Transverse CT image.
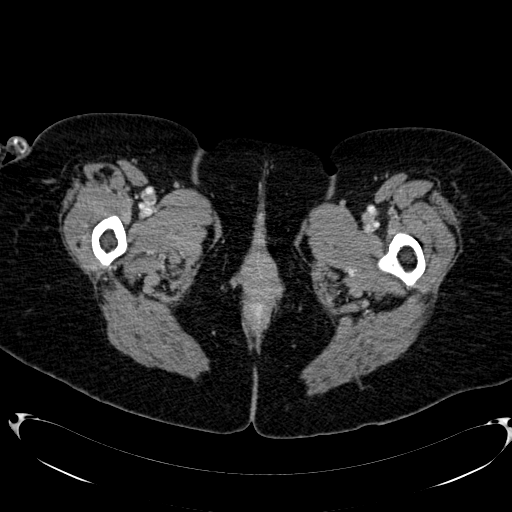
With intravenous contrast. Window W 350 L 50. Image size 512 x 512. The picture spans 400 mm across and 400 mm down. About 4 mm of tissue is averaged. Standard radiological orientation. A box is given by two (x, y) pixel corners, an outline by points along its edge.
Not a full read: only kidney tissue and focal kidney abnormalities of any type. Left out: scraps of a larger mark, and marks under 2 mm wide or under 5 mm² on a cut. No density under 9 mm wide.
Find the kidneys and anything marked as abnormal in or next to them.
This slice is about 20 cm below the level of the kidneys and shows no kidney.